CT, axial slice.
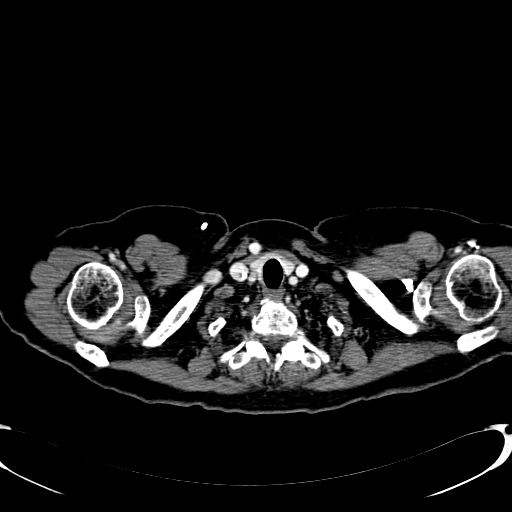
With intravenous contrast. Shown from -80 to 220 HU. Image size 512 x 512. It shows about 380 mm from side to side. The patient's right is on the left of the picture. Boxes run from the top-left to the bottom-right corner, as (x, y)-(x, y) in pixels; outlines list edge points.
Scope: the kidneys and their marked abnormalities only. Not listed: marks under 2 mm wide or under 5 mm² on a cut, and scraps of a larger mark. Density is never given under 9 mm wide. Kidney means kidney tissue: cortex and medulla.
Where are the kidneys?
The slice lies above the level of the kidneys, by roughly 26 cm; no kidney tissue is cut.
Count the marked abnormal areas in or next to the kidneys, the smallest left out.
None.